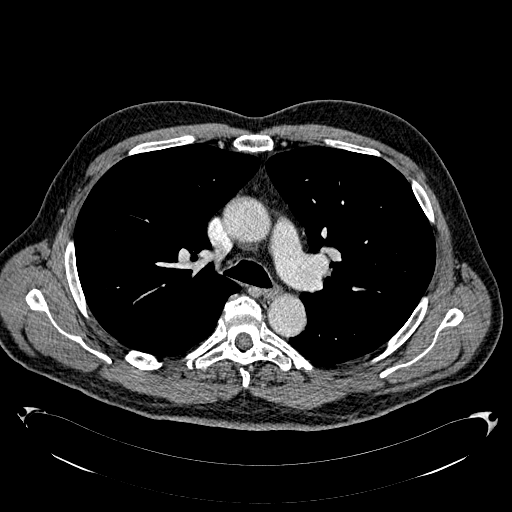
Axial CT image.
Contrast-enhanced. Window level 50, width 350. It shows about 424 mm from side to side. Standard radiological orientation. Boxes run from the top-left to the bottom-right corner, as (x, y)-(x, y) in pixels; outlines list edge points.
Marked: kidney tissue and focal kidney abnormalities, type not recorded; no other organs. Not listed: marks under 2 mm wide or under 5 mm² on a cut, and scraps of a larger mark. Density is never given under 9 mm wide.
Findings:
No kidney is on this slice, which lies roughly 18 cm above the level of the kidney.